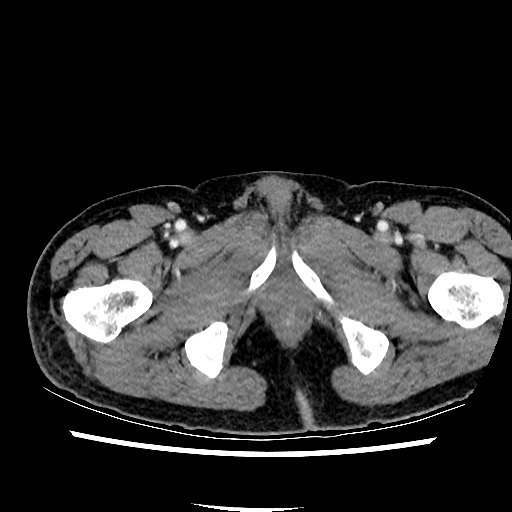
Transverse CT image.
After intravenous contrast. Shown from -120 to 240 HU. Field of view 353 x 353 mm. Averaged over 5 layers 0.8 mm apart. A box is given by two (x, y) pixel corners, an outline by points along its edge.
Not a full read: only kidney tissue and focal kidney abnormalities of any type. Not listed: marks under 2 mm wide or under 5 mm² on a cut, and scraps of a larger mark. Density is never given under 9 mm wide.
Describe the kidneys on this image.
No kidney is on this slice, which lies about 22 cm below the level of the kidneys.